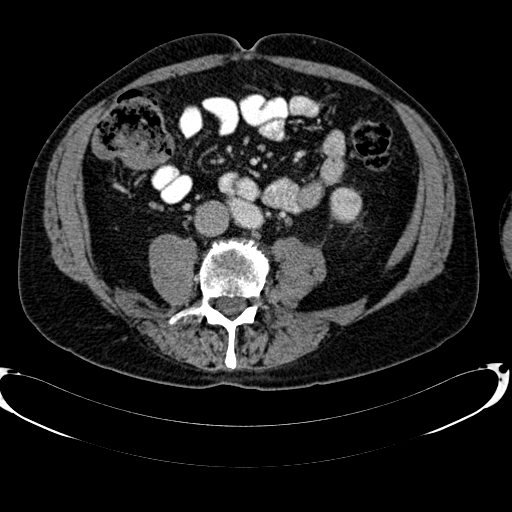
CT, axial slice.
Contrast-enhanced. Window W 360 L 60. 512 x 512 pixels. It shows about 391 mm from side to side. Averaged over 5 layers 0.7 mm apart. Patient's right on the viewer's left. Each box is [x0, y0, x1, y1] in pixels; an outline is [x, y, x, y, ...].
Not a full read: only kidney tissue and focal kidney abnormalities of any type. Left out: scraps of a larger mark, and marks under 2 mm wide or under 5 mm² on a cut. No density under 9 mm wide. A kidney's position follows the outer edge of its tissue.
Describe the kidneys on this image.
The right kidney is not seen on this cut. Left kidney [328, 185, 365, 225]; the slice crosses its lower pole.